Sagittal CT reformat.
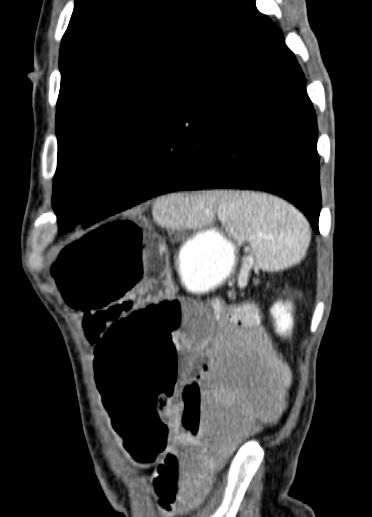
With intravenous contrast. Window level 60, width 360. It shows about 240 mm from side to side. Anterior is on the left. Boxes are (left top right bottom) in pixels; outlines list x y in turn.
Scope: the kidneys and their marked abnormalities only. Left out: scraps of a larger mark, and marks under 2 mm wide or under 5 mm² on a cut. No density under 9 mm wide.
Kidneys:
Left kidney tissue: (269 301 296 336).
No abnormality is recorded in the left kidney on this cut.